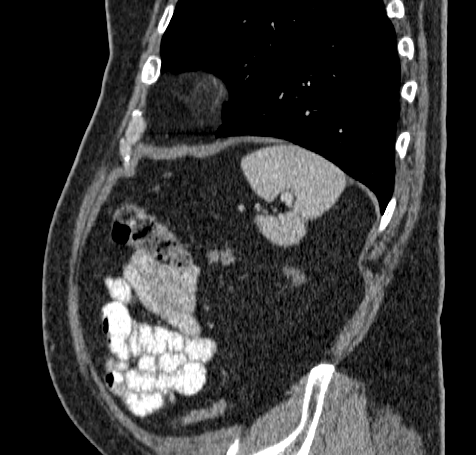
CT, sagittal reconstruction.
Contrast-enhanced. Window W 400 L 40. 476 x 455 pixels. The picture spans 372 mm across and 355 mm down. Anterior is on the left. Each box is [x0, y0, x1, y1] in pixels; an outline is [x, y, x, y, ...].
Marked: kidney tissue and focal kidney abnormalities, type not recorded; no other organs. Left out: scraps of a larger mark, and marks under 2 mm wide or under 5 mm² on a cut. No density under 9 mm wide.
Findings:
No left kidney tissue is outlined on this cut, only the focal lesion.
8 x 8 mm focal lesion of the left kidney, at [282, 266, 292, 277].
Left renal focal lesion, at [292, 272, 307, 285]; only its edge is cut here.